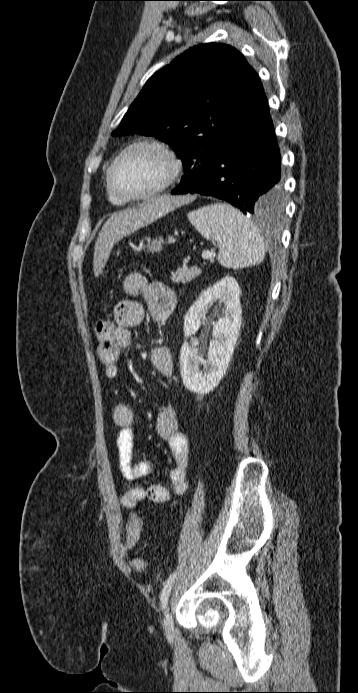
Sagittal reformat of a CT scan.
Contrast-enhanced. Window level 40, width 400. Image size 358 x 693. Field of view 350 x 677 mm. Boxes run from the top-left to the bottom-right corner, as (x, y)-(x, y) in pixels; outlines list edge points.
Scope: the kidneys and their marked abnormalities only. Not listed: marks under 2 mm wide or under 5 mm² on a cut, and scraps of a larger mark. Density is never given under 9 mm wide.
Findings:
The left renal parenchyma is at (179, 274)-(243, 395).
No focal abnormality is recorded in the left kidney on this cut.